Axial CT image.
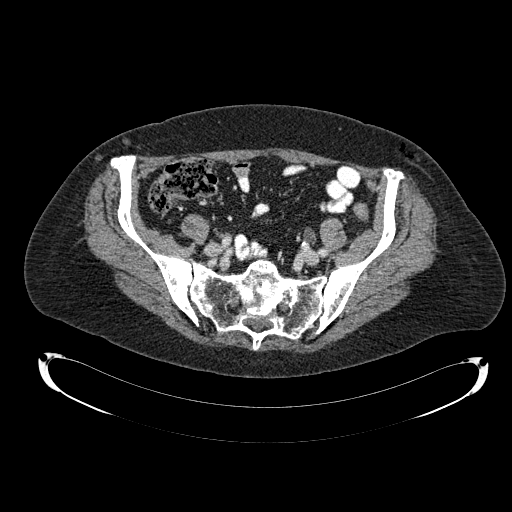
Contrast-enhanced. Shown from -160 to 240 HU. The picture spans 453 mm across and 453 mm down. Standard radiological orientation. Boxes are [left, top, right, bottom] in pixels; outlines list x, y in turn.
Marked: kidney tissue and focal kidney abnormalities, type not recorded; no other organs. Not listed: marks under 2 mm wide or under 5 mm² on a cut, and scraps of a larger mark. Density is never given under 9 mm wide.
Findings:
This slice is about 7 cm below the level of the kidneys and shows no kidney.